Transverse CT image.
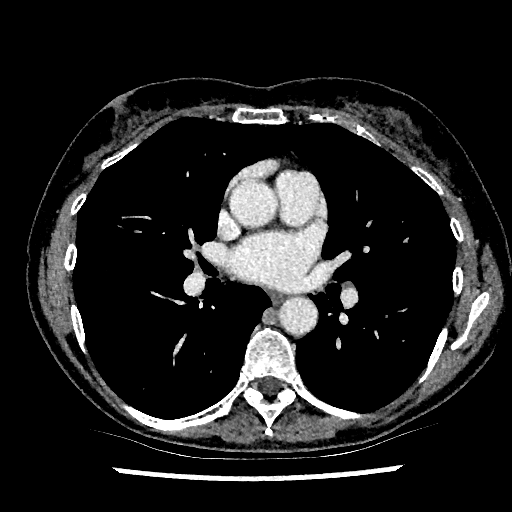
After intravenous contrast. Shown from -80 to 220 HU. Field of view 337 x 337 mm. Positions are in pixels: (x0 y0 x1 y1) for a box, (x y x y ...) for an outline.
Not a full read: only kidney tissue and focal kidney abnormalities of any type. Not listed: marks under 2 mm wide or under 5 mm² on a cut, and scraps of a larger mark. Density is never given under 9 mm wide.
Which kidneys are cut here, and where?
This slice is about 13 cm above the level of the kidneys and shows no kidney.
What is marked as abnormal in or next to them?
None.